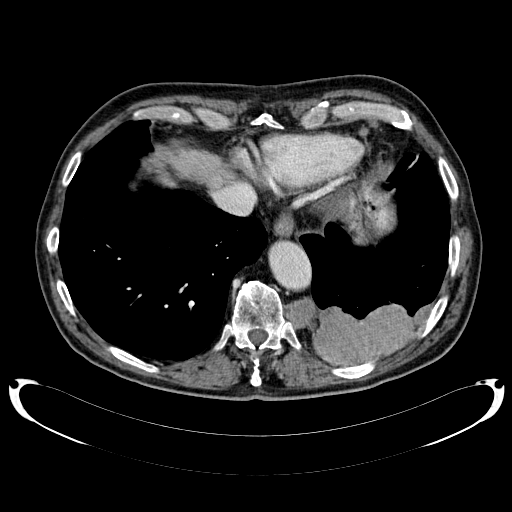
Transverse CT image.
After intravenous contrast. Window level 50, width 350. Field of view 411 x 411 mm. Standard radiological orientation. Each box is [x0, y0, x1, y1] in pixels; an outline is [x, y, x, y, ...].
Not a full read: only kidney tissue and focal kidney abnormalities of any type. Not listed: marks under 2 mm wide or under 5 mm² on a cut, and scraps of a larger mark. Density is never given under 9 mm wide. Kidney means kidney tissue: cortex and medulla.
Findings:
This slice is roughly 5 cm above the level of the kidneys and shows no kidney.